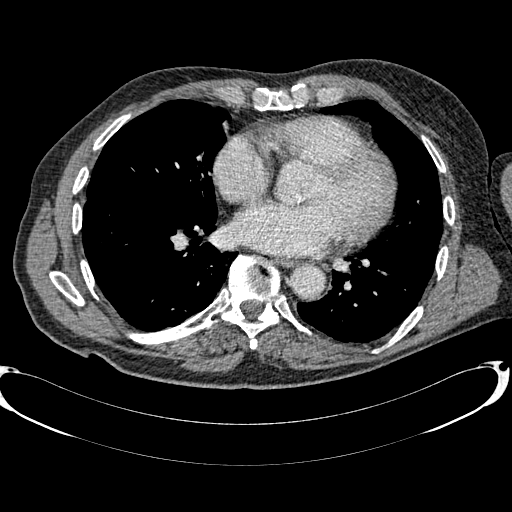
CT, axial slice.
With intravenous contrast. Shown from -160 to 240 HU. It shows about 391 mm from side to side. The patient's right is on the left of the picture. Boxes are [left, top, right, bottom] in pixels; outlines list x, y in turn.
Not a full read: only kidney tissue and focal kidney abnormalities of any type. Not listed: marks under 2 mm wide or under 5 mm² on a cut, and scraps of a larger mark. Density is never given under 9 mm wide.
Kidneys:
This slice is roughly 12 cm above the level of the kidneys and shows no kidney.